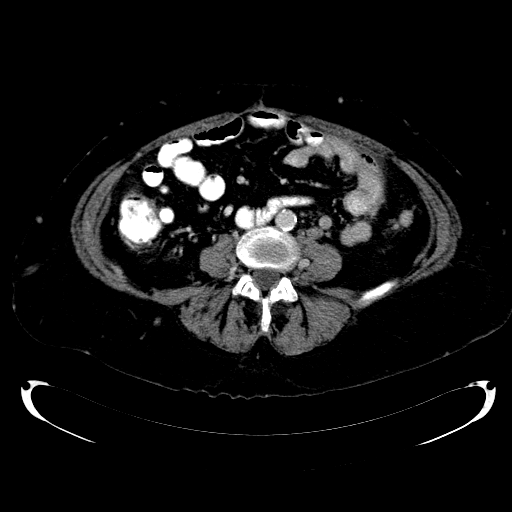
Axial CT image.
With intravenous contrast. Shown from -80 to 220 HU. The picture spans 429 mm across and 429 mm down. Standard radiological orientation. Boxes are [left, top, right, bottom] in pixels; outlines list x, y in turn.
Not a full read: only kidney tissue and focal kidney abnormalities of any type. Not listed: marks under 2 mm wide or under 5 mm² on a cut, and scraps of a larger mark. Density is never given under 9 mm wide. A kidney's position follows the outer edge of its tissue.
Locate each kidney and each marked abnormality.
This slice is less than 3 cm below the level of the kidney and shows no kidney.